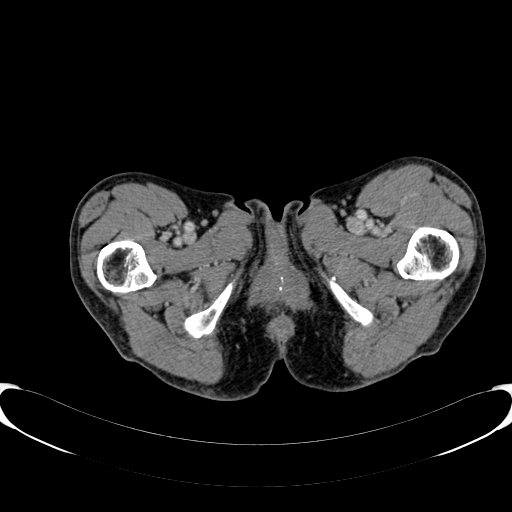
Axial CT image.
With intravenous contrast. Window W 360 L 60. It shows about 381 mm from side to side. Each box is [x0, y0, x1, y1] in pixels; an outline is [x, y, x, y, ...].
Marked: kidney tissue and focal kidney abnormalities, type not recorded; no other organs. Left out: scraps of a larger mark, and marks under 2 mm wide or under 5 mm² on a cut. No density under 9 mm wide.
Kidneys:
No kidney is on this slice, which lies roughly 19 cm below the level of the kidneys.